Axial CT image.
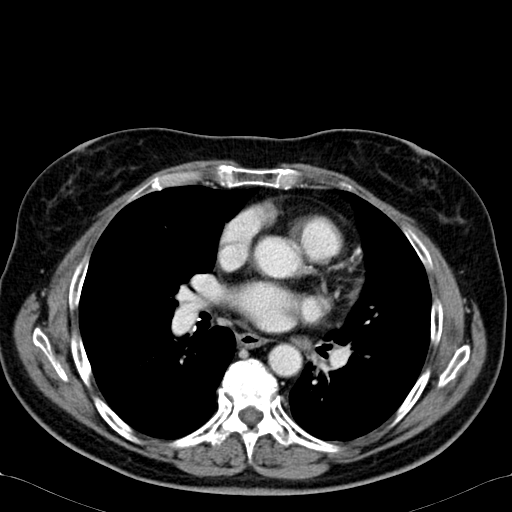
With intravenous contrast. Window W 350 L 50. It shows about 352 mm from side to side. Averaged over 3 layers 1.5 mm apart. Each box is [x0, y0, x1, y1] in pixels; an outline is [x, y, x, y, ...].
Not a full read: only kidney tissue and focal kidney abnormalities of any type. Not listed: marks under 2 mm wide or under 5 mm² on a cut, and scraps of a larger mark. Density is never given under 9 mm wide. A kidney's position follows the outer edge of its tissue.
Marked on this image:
The slice lies above the level of the kidney, by roughly 13 cm; no kidney tissue is cut.